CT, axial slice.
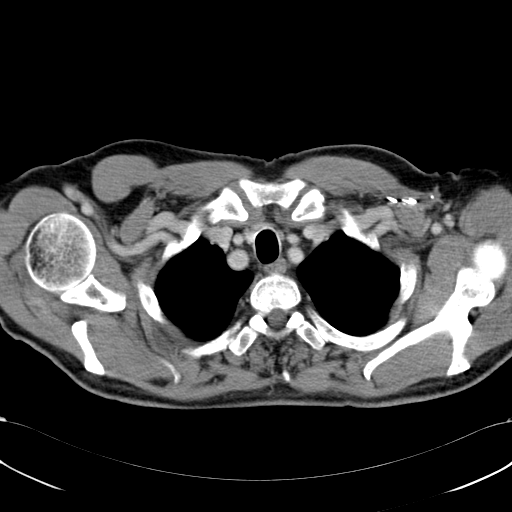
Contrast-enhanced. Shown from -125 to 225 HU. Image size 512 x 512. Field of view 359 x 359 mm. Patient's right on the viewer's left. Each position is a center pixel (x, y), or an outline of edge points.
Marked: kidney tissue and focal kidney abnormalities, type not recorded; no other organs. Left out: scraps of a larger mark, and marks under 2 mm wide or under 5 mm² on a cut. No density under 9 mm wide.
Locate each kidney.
This slice is roughly 26 cm above the level of the kidneys and shows no kidney.
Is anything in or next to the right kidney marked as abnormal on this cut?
No.
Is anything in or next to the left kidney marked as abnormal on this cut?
No.